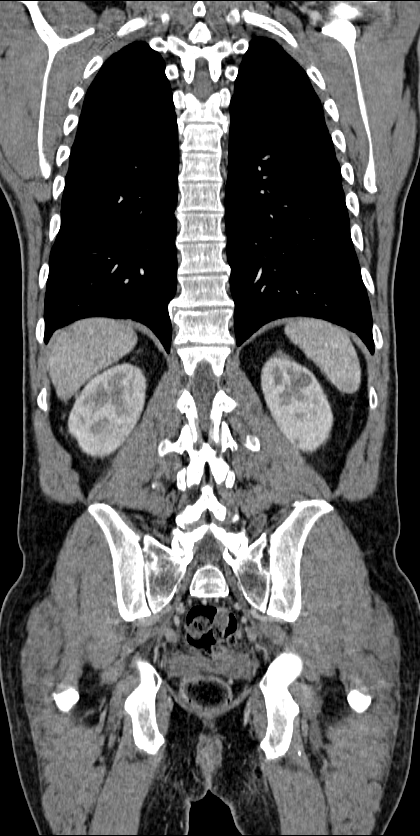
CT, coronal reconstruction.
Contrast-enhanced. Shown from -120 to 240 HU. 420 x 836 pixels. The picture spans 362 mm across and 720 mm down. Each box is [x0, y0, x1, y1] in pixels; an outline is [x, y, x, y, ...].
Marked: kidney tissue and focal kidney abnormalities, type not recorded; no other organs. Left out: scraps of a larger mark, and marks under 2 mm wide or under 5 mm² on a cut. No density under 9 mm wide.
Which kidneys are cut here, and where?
Right kidney tissue: [66, 360, 148, 458]. Left kidney tissue: [259, 348, 335, 455].
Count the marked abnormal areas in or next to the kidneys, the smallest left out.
One.
The left kidney has a focal lesion of 5 x 5 mm, medial part, at [293, 438, 301, 445].